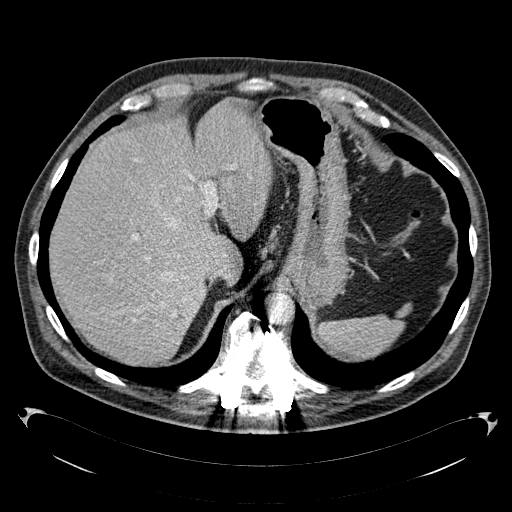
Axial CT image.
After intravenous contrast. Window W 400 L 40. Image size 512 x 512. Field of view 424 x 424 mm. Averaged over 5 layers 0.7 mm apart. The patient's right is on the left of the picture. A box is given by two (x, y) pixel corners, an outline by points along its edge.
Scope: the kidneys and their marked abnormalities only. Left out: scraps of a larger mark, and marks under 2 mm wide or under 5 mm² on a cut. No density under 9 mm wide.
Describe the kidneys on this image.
The slice lies above the level of the kidney, by roughly 3 cm; no kidney tissue is cut.